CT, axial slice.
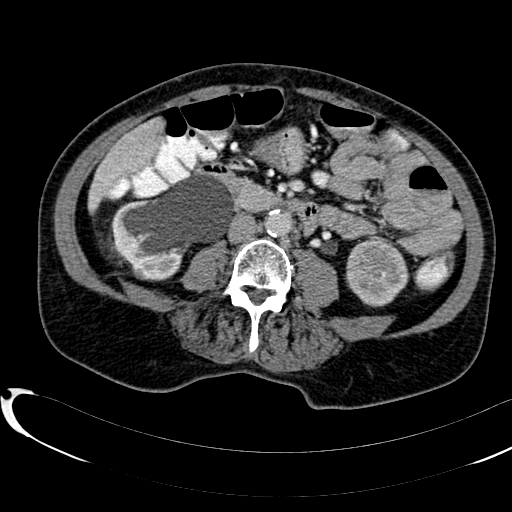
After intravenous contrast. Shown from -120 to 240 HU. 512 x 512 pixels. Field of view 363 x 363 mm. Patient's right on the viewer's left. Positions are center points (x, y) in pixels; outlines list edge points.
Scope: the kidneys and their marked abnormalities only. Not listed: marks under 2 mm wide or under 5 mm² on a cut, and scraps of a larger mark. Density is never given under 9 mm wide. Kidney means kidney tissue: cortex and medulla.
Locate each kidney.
Right kidney tissue: outline (133, 201) (147, 201) (145, 203) (147, 205) (129, 211) (124, 215) (123, 226) (128, 235) (134, 241) (136, 241) (139, 246) (150, 256) (168, 255) (173, 253) (183, 254) (178, 271) (168, 279) (144, 279) (142, 271) (140, 269) (133, 269) (133, 267) (126, 260) (120, 251) (118, 251) (118, 248) (117, 247) (115, 249) (112, 227) (114, 218) (123, 206) (127, 205) (127, 203) (134, 203) (135, 203). Left kidney tissue: outline (368, 240) (384, 240) (387, 243) (394, 245) (401, 252) (403, 259) (406, 262) (406, 266) (408, 267) (408, 284) (389, 305) (384, 307) (372, 307) (365, 305) (351, 291) (350, 287) (347, 284) (346, 274) (348, 257) (350, 256) (351, 251) (354, 249) (355, 245) (361, 243) (362, 241), at the level of its lower third.
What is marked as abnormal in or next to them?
The right kidney has a focal abnormality of 9 x 6 mm, posterior part, at center (138, 274).
No focal abnormality is marked in the left kidney on this image.